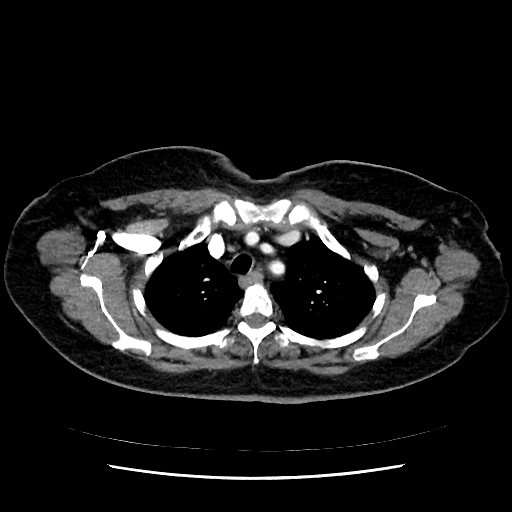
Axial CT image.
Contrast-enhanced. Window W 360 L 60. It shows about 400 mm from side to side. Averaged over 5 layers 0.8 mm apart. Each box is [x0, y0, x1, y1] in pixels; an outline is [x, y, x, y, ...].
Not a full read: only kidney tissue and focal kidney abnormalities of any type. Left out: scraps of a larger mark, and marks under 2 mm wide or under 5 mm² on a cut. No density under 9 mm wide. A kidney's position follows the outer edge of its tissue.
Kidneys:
This slice is about 18 cm above the level of the kidneys and shows no kidney.